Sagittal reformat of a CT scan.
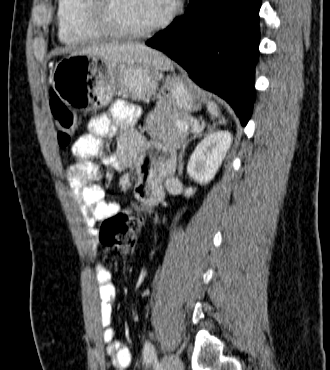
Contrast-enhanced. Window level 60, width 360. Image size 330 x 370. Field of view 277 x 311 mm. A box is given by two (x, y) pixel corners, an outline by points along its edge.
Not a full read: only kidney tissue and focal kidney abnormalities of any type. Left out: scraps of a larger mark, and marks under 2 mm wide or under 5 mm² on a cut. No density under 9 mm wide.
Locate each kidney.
Left kidney tissue: (186, 128)-(233, 186).
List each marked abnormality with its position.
No focal lesion is recorded in the left kidney on this cut.